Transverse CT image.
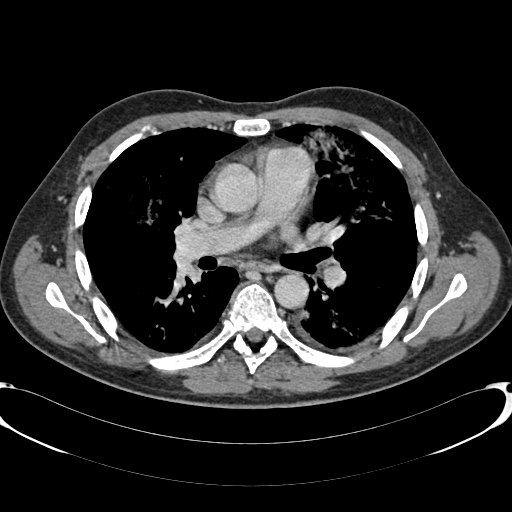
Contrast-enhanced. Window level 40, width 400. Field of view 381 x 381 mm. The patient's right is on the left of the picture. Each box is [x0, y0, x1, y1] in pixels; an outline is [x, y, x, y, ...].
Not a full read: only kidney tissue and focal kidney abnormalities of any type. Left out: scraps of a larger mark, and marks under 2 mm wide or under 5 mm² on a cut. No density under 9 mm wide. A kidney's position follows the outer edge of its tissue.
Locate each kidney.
The slice lies above the level of the kidneys, by roughly 13 cm; no kidney tissue is cut.
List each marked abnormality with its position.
None.